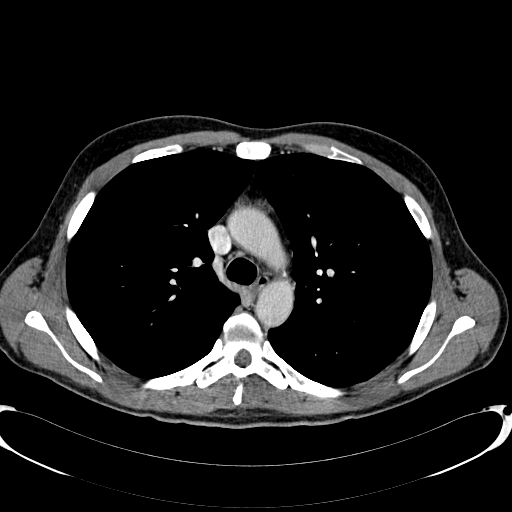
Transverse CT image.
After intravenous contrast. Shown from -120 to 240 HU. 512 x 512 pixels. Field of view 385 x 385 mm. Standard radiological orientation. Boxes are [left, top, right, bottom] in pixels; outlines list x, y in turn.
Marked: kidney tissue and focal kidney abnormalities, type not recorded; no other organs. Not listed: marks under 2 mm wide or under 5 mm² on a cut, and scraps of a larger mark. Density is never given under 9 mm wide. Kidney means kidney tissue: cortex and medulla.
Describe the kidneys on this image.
This slice is about 21 cm above the level of the kidneys and shows no kidney.